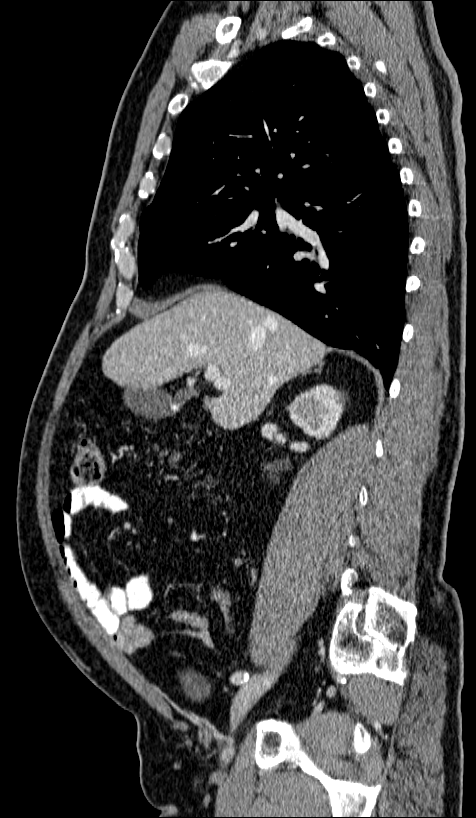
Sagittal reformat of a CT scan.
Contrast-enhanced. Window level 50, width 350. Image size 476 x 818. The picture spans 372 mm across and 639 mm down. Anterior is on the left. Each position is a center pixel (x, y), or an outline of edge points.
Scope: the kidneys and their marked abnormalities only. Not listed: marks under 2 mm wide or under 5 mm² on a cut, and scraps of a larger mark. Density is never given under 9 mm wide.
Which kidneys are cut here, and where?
Right kidney tissue: outline (316, 385) (331, 386) (339, 392) (340, 394) (338, 400) (343, 402) (339, 419) (335, 428) (331, 434) (320, 440) (316, 440) (308, 436) (303, 430) (296, 424) (294, 424) (290, 418) (290, 411) (293, 401) (302, 392) (305, 392) (309, 388).
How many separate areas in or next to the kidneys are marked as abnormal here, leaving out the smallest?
Two.
- Right renal focal lesion, at center (274, 476); only its edge is cut here.
- Right renal focal lesion, at center (343, 397); only its edge is cut here.